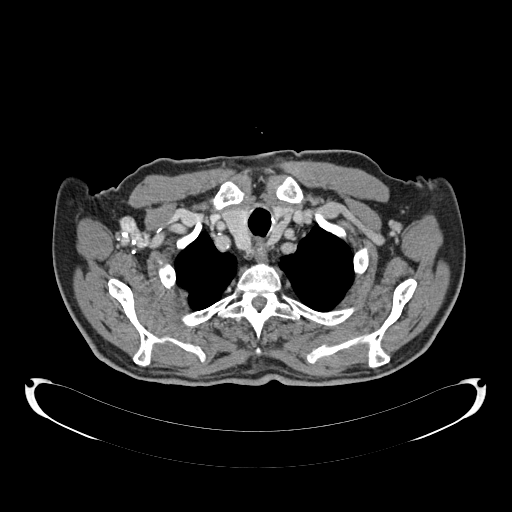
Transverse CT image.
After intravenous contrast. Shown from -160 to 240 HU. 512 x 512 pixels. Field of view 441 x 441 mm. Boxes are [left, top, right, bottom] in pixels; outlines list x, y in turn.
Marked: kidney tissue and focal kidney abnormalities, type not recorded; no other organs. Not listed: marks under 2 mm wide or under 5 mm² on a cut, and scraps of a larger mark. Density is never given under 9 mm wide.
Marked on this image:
This slice is about 25 cm above the level of the kidneys and shows no kidney.